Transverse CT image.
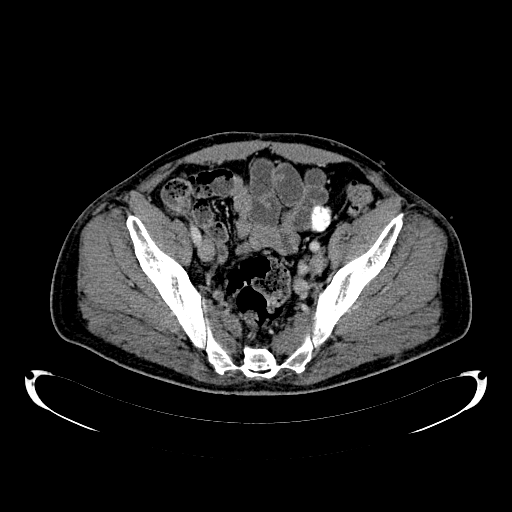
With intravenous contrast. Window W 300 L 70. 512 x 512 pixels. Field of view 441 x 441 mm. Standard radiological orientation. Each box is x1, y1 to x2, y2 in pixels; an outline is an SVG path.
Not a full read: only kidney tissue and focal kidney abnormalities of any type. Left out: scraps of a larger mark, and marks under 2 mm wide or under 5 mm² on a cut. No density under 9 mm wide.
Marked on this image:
No kidney is on this slice, which lies roughly 9 cm below the level of the kidneys.